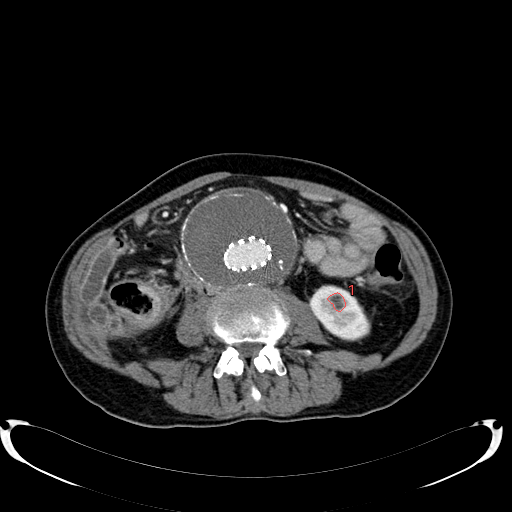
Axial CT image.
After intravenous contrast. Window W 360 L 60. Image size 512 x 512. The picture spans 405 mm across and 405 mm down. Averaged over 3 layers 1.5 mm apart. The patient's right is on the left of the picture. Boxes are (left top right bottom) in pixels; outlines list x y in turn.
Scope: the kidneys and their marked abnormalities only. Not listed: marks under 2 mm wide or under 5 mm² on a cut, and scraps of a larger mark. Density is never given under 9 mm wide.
No right kidney on this image. Left kidney (308 284 372 342), at the level of its lower pole.
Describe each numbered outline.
1. Abnormality of the left kidney, anterior part, 13 mm, average density 15 HU, lower than the kidney tissue beside it (about 150 HU).